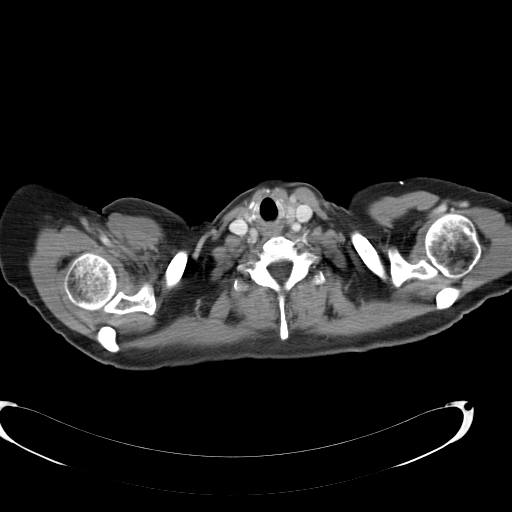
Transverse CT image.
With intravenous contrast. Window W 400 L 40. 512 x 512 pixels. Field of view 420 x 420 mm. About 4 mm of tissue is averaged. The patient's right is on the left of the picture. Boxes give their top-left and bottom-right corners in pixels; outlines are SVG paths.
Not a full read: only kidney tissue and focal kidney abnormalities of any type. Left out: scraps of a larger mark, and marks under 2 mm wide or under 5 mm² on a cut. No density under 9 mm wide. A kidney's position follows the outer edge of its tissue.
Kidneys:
No kidney is on this slice, which lies roughly 26 cm above the level of the kidneys.